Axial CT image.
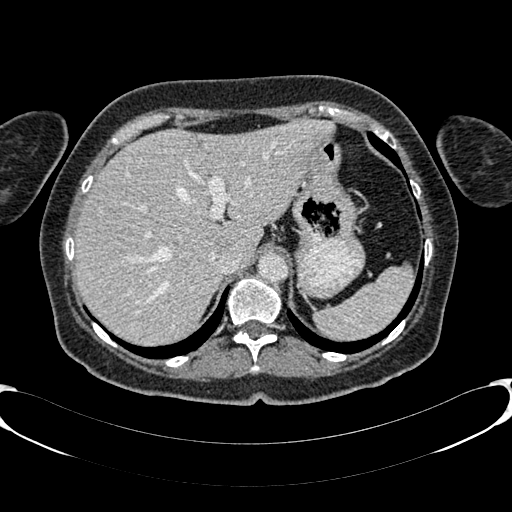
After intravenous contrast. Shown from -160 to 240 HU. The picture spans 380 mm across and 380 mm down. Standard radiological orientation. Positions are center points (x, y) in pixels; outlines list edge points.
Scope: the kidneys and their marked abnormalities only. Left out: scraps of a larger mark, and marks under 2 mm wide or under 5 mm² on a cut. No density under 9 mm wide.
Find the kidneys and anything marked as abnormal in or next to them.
No kidney is on this slice, which lies roughly 3 cm above the level of the kidney.